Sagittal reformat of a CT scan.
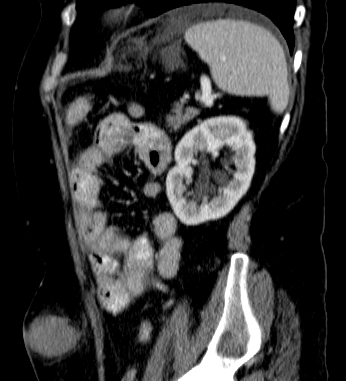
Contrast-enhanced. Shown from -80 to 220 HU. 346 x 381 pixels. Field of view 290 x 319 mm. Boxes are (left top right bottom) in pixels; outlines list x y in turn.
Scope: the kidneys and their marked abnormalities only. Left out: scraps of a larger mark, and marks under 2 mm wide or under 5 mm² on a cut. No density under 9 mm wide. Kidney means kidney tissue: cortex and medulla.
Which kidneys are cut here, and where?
Left kidney tissue: outline (221 115 232 115 242 119 246 123 249 131 252 133 255 145 255 164 251 183 244 196 227 215 215 221 205 222 199 225 187 226 179 220 174 213 168 200 166 191 167 175 168 172 176 164 175 151 178 143 185 133 200 122 208 118 213 118).
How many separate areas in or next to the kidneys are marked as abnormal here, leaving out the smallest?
Three.
Area marked in the left renal sinus, outline (202 163 209 163 210 168 216 168 220 170 223 170 229 175 234 177 232 177 229 181 227 181 225 183 214 183 210 181 209 182 210 183 214 187 214 191 212 194 213 197 204 197 201 199 193 199 192 196 196 191 195 189 198 186 197 181 200 180 199 179 197 179 199 175 197 172 200 171 198 170 197 165); as with every area marked in the sinus, lesion and collecting system are not told apart; average density 5 HU, lower than the kidney tissue beside it (about 85 HU).
Marked area at the sinus of the left kidney, at (198 154 209 162).
Area marked in the left renal sinus, at (222 155 233 161).